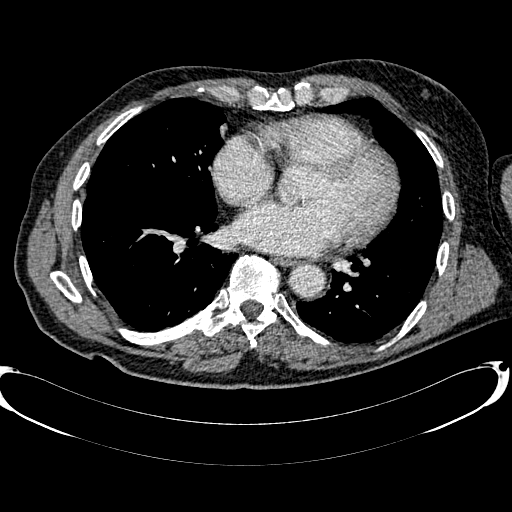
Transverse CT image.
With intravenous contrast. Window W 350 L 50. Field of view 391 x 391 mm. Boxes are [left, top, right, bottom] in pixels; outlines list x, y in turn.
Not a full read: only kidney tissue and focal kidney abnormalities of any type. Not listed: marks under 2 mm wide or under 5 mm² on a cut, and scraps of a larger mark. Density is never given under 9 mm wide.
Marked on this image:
No kidney is on this slice, which lies about 11 cm above the level of the kidneys.